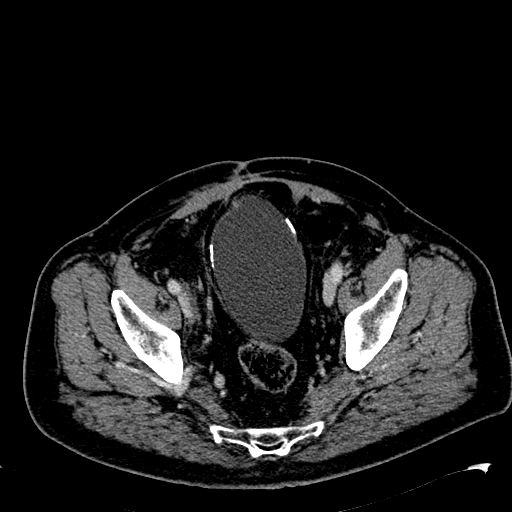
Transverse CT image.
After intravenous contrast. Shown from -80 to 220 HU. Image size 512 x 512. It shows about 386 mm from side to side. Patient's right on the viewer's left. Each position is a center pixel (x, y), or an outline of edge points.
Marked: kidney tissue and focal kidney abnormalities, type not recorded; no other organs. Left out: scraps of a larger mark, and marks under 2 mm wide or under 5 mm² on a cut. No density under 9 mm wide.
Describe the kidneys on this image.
This slice is about 10 cm below the level of the kidney and shows no kidney.